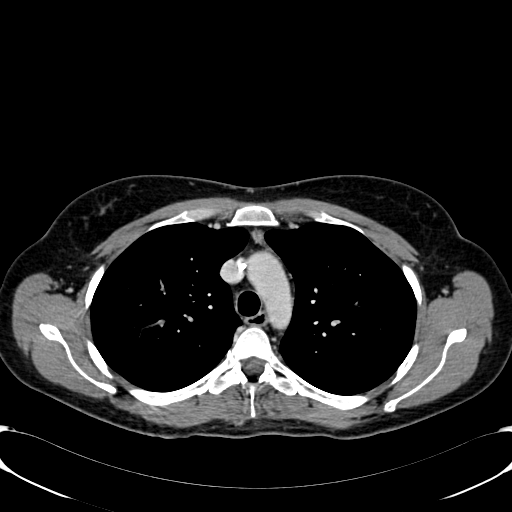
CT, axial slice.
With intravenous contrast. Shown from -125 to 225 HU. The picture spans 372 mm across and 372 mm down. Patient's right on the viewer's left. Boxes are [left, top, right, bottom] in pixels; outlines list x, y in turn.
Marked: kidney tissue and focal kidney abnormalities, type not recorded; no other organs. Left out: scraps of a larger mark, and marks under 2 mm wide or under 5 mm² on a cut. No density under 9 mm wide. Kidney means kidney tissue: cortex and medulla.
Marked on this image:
This slice is roughly 15 cm above the level of the kidneys and shows no kidney.